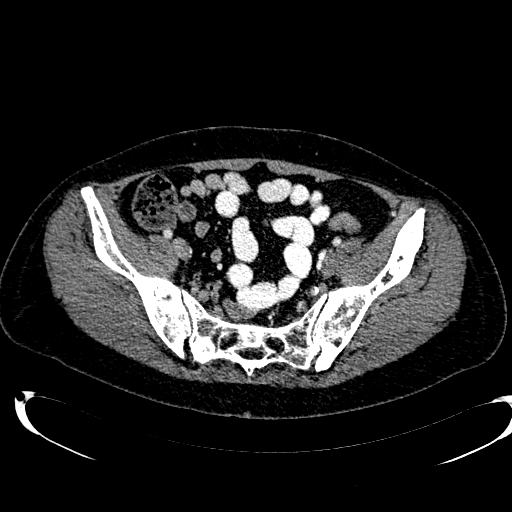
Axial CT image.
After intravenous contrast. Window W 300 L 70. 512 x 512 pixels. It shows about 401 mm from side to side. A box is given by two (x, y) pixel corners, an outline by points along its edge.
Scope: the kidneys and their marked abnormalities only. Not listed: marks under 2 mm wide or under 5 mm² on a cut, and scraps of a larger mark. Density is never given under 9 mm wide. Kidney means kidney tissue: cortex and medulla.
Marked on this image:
This slice is about 6 cm below the level of the kidneys and shows no kidney.